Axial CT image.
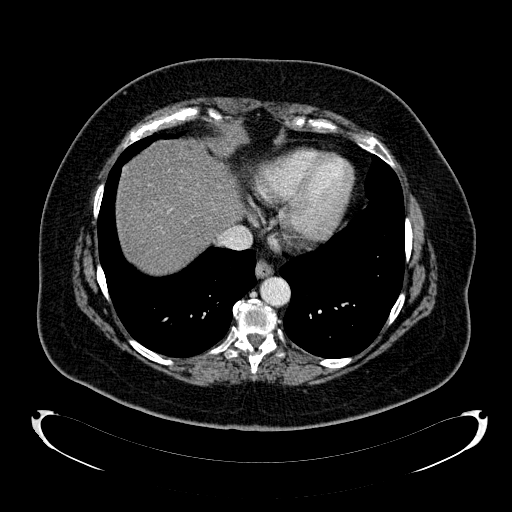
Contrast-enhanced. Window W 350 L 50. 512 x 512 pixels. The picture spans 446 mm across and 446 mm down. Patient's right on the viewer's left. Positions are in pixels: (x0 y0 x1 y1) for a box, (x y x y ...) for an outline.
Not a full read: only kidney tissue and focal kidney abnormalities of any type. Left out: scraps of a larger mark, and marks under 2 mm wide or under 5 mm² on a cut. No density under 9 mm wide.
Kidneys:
No kidney is on this slice, which lies roughly 8 cm above the level of the kidneys.